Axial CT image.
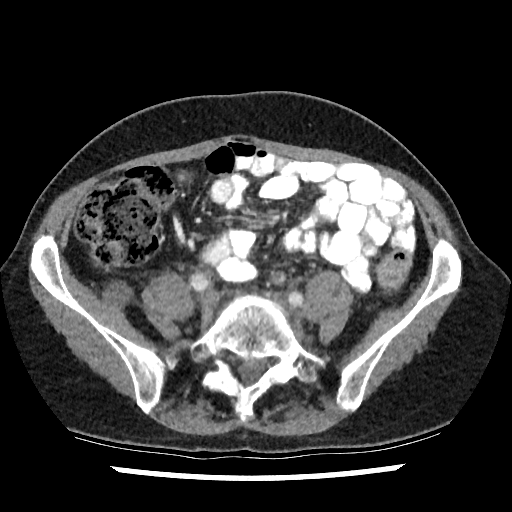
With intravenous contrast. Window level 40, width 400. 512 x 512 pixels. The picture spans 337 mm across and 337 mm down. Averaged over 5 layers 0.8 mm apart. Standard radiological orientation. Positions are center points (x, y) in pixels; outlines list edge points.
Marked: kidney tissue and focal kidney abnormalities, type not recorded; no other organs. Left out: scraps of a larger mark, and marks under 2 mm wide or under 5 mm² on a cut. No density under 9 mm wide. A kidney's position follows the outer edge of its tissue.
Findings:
No kidney is on this slice, which lies about 5 cm below the level of the kidneys.